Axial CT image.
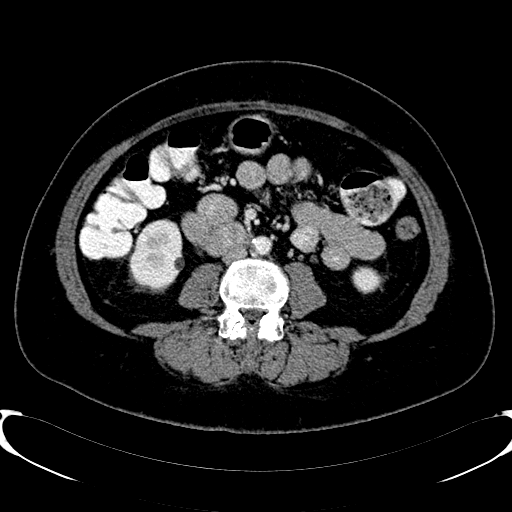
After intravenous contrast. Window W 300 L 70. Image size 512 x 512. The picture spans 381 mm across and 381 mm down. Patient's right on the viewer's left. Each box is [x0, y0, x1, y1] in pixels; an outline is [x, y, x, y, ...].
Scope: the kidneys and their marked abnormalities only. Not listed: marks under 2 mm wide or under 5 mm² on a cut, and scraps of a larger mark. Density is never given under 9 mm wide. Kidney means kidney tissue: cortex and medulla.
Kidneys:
Right kidney tissue: [130, 218, 184, 291]. The left renal parenchyma is at [350, 267, 384, 295], at the level of its lower pole.
Lesion of the right kidney, medial part, 1.1 x 0.8 cm, at [173, 256, 186, 273].
The left kidney shows no marked lesion here.